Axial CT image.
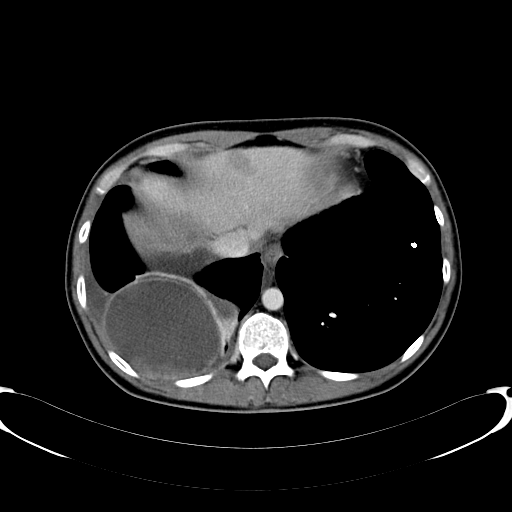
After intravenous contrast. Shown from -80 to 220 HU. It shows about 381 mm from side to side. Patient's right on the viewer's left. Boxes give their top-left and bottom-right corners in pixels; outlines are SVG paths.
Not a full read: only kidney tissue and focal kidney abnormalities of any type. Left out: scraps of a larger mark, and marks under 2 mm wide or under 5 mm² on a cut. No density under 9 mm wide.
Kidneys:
No kidney is on this slice, which lies roughly 3 cm above the level of the kidneys.